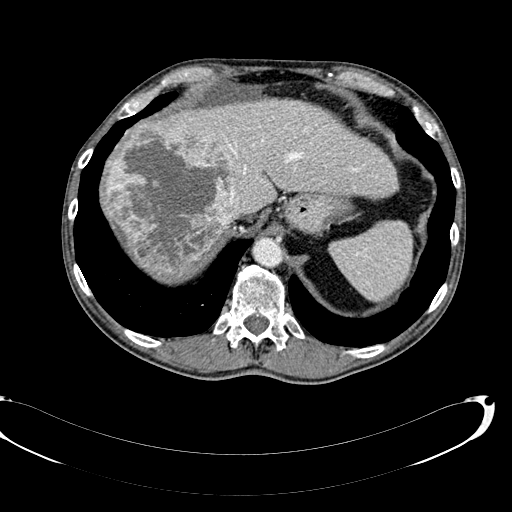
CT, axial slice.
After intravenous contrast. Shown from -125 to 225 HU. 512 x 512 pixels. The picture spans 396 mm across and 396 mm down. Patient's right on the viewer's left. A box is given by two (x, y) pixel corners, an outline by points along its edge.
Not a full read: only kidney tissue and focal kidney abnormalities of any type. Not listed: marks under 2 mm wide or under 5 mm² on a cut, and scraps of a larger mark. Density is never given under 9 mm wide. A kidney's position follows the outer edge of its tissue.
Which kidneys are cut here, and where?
The slice lies above the level of the kidney, by less than 3 cm; no kidney tissue is cut.
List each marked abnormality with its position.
None.